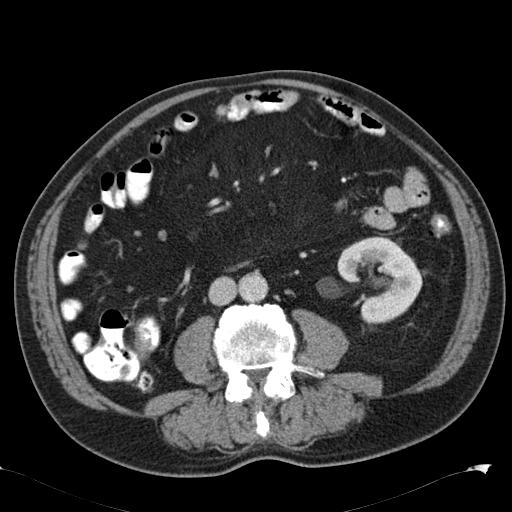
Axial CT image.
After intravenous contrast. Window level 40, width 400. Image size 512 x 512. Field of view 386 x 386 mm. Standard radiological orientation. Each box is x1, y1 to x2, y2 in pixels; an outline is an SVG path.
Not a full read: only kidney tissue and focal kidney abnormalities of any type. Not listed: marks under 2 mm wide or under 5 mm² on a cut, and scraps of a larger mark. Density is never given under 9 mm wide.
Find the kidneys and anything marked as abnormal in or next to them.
The right renal fossa holds no kidney. Left kidney tissue: x1=336 y1=235 x2=424 y2=326.
The left kidney shows no marked focal abnormality here.